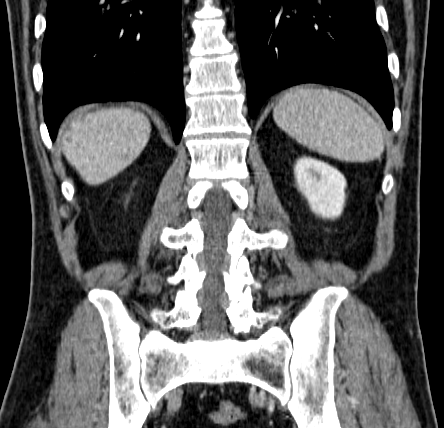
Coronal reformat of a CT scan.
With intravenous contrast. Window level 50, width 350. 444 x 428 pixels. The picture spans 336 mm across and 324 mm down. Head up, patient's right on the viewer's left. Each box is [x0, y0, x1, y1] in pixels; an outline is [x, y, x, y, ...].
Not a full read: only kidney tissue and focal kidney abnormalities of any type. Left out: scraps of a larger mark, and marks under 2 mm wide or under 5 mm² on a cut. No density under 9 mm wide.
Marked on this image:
No right kidney on this image. Left kidney [293, 154, 348, 220].